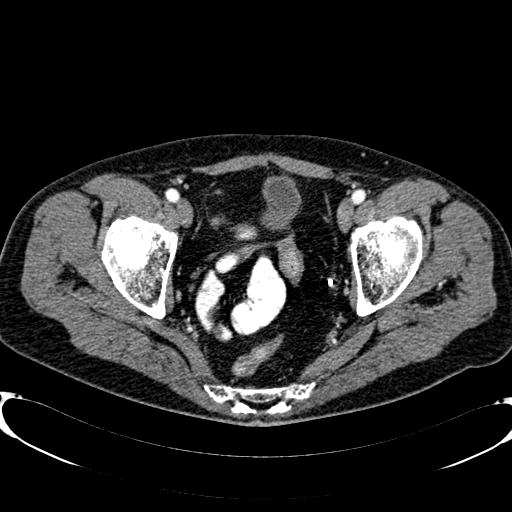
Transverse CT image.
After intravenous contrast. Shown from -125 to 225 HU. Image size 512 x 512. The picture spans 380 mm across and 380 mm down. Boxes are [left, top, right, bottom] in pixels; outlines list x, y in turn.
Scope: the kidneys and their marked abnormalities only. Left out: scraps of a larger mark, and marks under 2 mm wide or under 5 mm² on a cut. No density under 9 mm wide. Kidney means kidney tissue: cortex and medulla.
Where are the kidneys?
This slice is roughly 16 cm below the level of the kidneys and shows no kidney.
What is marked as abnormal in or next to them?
None.